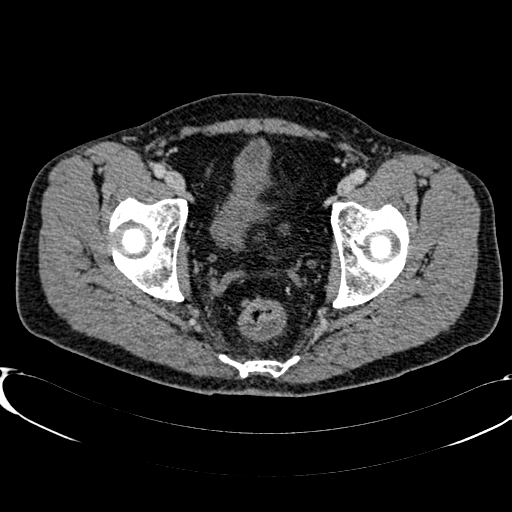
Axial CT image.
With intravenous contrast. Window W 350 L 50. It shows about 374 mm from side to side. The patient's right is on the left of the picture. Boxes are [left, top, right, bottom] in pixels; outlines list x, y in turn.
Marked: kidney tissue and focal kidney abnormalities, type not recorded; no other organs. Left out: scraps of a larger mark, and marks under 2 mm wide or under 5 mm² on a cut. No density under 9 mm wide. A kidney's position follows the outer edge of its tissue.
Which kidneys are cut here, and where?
No kidney is on this slice, which lies roughly 17 cm below the level of the kidneys.
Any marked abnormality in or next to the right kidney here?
No.
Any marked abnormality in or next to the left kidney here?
No.